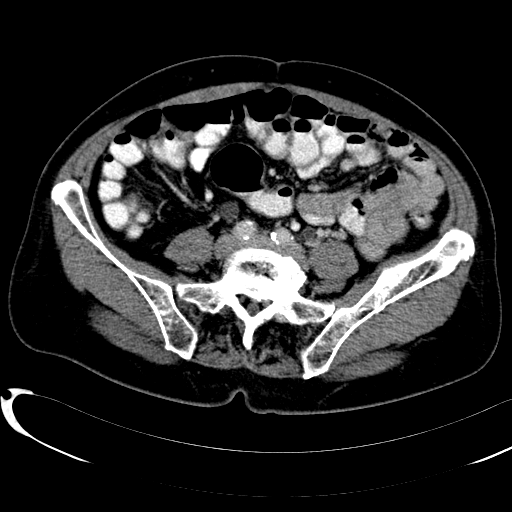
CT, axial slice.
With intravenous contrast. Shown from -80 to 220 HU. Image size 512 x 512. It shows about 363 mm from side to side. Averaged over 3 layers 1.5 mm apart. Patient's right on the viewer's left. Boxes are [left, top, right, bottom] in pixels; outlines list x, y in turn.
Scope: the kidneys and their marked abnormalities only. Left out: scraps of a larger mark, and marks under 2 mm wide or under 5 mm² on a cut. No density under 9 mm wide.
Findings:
No kidney is on this slice, which lies less than 3 cm below the level of the kidneys.